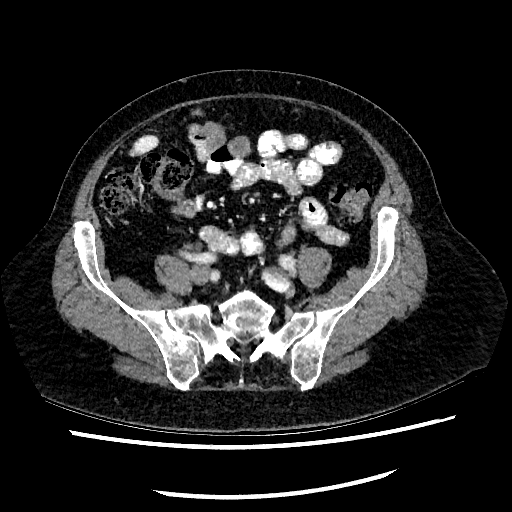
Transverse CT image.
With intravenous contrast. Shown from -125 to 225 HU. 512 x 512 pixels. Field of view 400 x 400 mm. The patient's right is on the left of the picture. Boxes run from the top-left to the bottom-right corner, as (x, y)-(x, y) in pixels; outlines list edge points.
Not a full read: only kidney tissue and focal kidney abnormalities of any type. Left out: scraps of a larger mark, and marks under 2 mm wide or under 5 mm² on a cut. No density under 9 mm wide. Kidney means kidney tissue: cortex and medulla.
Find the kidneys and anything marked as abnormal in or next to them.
This slice is about 4 cm below the level of the kidneys and shows no kidney.